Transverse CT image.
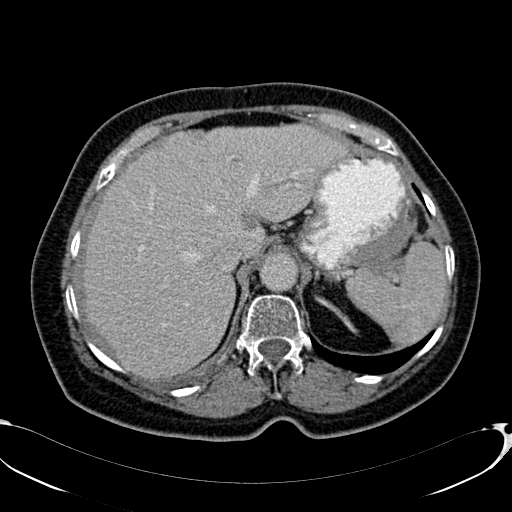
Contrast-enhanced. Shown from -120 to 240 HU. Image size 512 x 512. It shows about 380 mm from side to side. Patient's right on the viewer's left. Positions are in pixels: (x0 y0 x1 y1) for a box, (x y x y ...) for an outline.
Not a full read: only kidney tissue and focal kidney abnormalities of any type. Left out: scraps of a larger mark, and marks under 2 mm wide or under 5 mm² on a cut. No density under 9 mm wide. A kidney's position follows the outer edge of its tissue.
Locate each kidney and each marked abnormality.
The slice lies above the level of the kidneys, by less than 3 cm; no kidney tissue is cut.